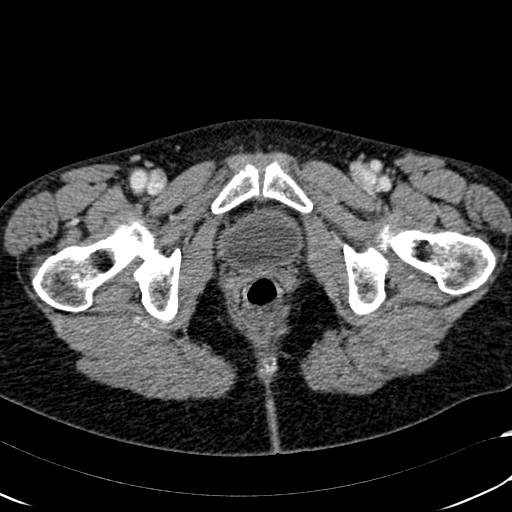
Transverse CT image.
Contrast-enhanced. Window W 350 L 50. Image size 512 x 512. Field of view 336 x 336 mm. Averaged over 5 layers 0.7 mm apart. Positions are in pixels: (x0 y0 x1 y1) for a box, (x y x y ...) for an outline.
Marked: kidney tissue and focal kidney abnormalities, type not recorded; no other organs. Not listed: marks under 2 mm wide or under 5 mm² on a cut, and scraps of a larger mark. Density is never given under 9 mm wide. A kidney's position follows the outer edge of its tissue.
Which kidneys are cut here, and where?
The slice lies below the level of the kidneys, by roughly 18 cm; no kidney tissue is cut.
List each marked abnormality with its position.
None.